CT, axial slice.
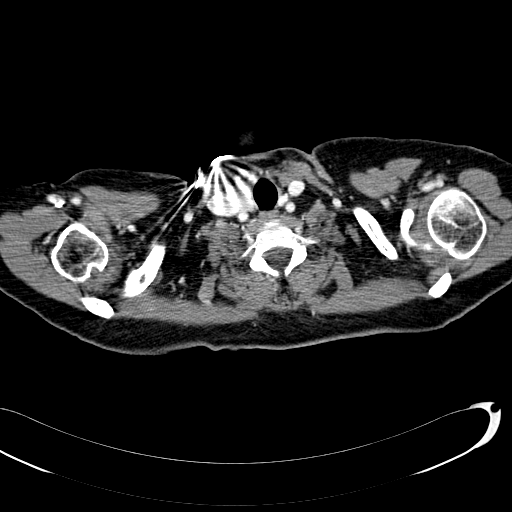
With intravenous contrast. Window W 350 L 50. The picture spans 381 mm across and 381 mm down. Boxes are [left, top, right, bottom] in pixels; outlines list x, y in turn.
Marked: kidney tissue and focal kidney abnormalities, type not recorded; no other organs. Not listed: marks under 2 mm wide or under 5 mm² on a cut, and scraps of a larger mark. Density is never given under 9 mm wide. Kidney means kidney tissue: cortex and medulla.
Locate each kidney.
This slice is roughly 28 cm above the level of the kidneys and shows no kidney.
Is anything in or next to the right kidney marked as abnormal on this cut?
No.
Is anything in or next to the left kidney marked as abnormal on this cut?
No.